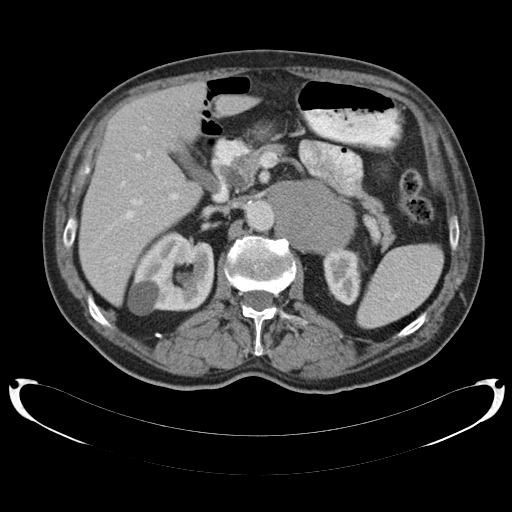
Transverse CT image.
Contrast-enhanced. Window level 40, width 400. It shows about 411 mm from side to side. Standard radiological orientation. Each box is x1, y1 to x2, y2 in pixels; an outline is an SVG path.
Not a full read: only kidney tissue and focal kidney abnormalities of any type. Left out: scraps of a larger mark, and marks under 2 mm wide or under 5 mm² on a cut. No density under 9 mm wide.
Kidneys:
Right kidney tissue: outline M168 235H177L184 240H187L190 244L210 245L209 246L212 249L214 263L212 285L205 301L195 308L186 310L156 309L151 312L159 296V288L154 282L149 280L133 285L132 284L136 271L147 253L158 242Z. Left kidney x1=322 y1=248 x2=362 y2=307; the slice crosses its upper pole.
[{"finding": "focal abnormality", "kidney": "right", "site": "posterolateral part", "size": "30 by 23 mm", "density": "about 10 HU inside, near water density", "location": "x1=127 y1=279 x2=160 y2=316"}]
No focal abnormality is marked in the left kidney on this image.